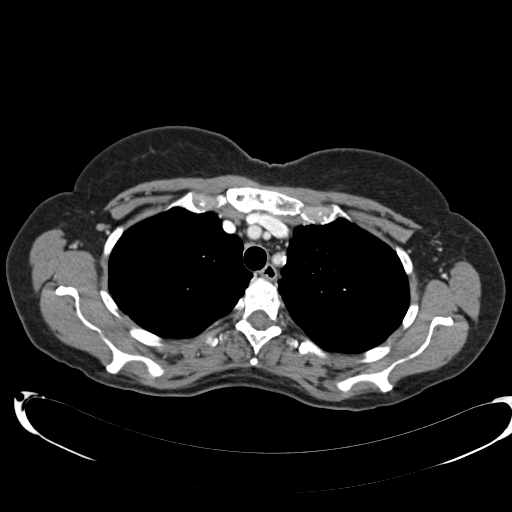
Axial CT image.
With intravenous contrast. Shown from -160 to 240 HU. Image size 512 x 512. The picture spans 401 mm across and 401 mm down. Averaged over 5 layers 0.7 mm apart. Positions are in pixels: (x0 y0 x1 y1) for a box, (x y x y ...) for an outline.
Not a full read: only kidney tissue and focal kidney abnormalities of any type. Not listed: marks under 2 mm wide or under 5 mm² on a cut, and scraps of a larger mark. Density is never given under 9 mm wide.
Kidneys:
This slice is about 22 cm above the level of the kidneys and shows no kidney.